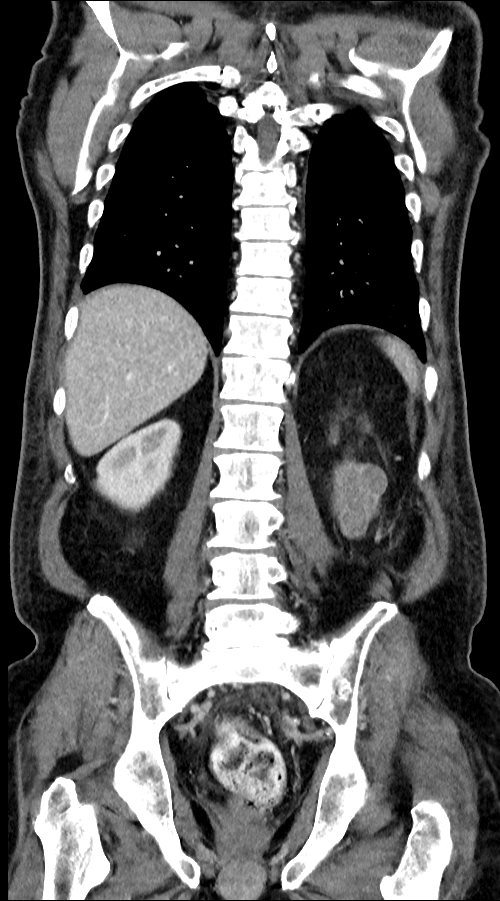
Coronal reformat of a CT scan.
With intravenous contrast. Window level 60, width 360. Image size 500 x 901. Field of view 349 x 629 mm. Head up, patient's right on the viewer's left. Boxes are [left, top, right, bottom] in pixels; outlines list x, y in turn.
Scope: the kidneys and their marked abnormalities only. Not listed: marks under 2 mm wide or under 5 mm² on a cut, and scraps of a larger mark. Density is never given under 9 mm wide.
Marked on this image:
Right kidney tissue: outline [164, 417, 175, 420, 181, 429, 181, 438, 178, 451, 174, 459, 174, 465, 172, 468, 171, 476, 162, 491, 157, 494, 144, 509, 133, 513, 130, 511, 122, 510, 107, 500, 98, 491, 95, 485, 97, 477, 97, 467, 105, 454, 119, 442, 126, 437, 143, 429, 147, 425, 154, 423]. On the left, this cut meets only the focal abnormality; it joins the kidney tissue on other slices.
[{"finding": "focal abnormality", "kidney": "left", "size": "53 by 39 mm", "density": "attenuation near 70 HU", "location": "outline [342, 463, 376, 466, 383, 470, 388, 479, 387, 487, 379, 500, 377, 509, 368, 522, 369, 526, 366, 532, 358, 538, 352, 538, 343, 534, 342, 525, 336, 508, 336, 466]"}]
The right kidney shows no marked focal abnormality here.